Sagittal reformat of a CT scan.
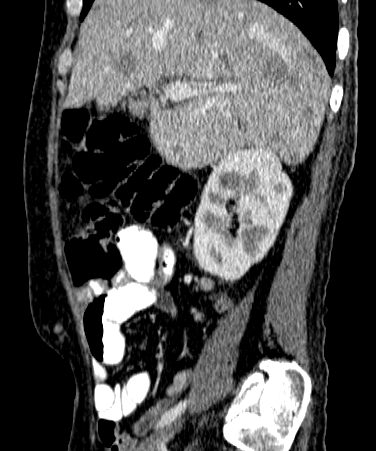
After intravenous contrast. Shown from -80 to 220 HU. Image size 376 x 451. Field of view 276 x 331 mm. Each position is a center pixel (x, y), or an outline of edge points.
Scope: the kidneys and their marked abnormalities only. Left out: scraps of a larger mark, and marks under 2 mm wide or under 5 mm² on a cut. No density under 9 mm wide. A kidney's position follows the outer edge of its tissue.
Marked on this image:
Right kidney tissue: outline (258, 147) (265, 147) (278, 159) (281, 169) (288, 176) (288, 179) (293, 186) (293, 192) (283, 223) (279, 230) (279, 233) (272, 244) (271, 249) (264, 256) (263, 259) (258, 263) (255, 263) (250, 266) (245, 274) (240, 276) (236, 280) (226, 280) (224, 278) (219, 278) (213, 274) (210, 274) (201, 265) (198, 261) (198, 257) (195, 255) (196, 253) (193, 249) (193, 243) (194, 233) (196, 230) (196, 211) (199, 205) (202, 203) (202, 196) (208, 185) (210, 176) (215, 171) (218, 163) (220, 161) (224, 161) (226, 157) (230, 157) (232, 155) (241, 153) (243, 151) (247, 151) (249, 149) (256, 149).
The right kidney shows no marked focal lesion here.